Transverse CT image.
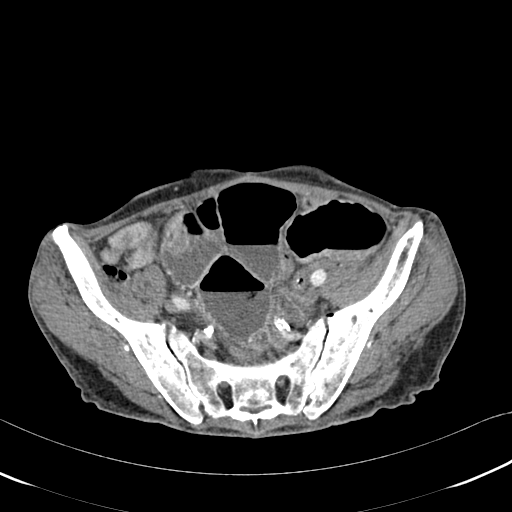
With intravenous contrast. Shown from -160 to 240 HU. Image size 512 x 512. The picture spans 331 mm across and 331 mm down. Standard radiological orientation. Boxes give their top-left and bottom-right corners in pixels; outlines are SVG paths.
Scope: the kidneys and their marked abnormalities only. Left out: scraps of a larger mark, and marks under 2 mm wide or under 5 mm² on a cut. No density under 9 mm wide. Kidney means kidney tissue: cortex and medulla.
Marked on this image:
No kidney is on this slice, which lies about 12 cm below the level of the kidneys.